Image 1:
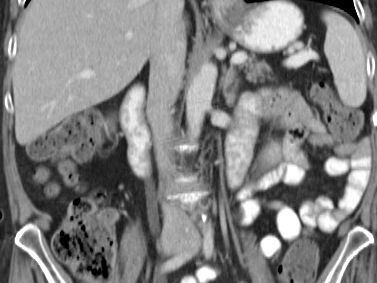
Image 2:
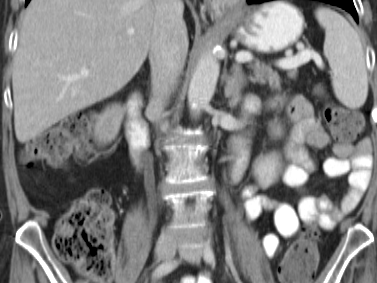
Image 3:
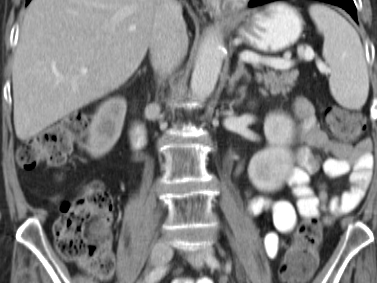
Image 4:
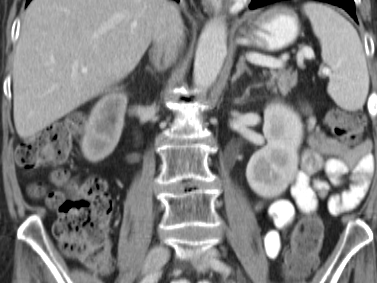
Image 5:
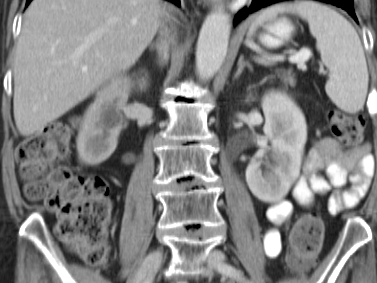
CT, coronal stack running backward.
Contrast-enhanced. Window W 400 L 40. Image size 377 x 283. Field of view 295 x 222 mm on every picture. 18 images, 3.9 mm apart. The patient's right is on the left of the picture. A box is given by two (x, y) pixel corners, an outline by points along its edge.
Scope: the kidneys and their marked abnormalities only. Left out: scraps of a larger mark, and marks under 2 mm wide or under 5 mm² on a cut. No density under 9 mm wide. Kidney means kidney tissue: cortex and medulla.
The left kidney comes into view on image 2. The right kidney comes into view on image 2. On image 4, right kidney (80, 88)-(129, 164) and left kidney (244, 99)-(305, 201). Images 1 to 5: no focal lesion recorded.
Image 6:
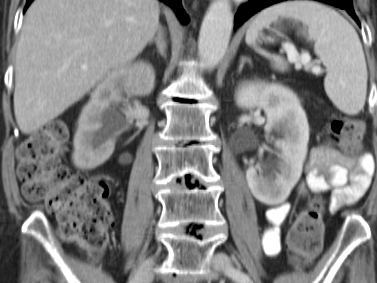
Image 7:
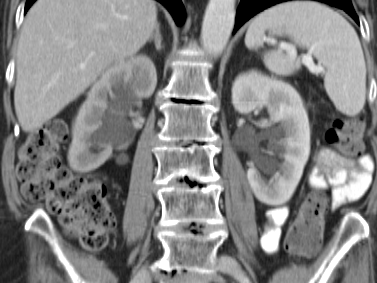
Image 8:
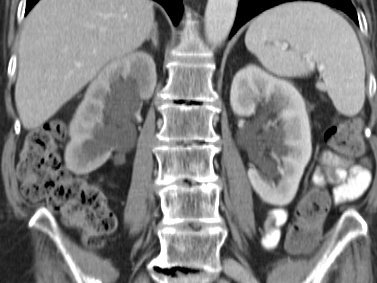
Image 6: right kidney (71, 59)-(157, 172) and left kidney (233, 78)-(312, 208). Images 6 to 8: no focal lesion recorded.
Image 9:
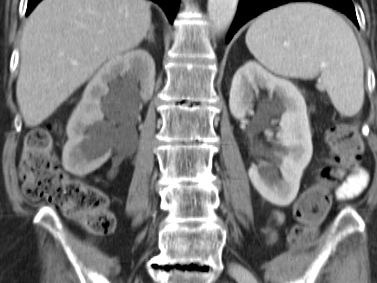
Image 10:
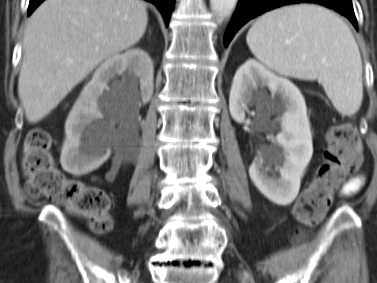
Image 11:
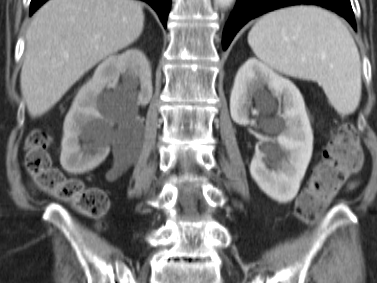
Image 10: right kidney (59, 44)-(156, 178) and left kidney (227, 57)-(315, 208). No focal lesion is marked on images 9 to 11.
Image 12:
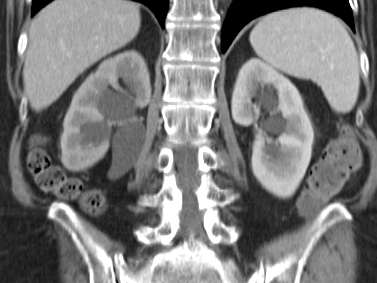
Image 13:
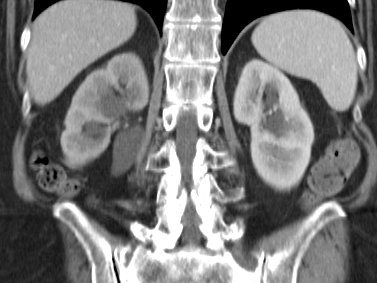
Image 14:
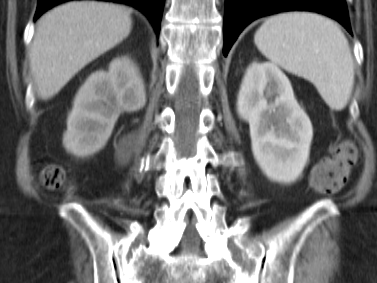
On image 14, right kidney (63, 55)-(148, 159) and left kidney (235, 59)-(315, 185). No focal lesion is marked on images 12 to 14.
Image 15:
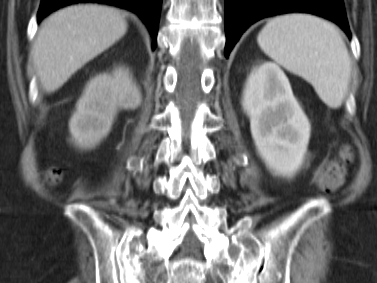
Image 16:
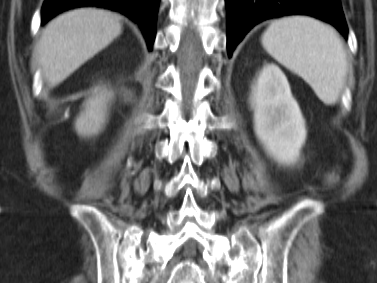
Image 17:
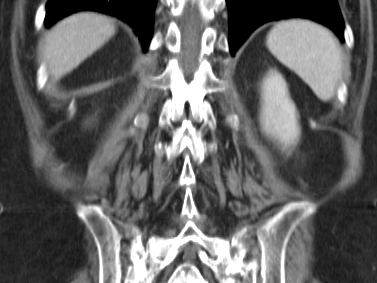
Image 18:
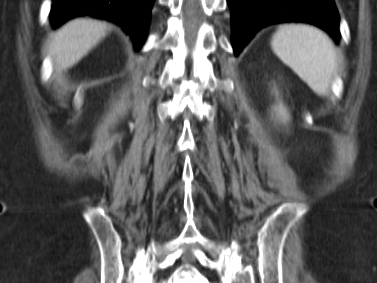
On image 16, right kidney (74, 88)-(115, 138) and left kidney (248, 62)-(308, 167). No focal lesion is marked on images 15 to 18. The right kidney ends on image 16. Left kidney: last seen on image 17.
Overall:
The right kidney measures about 11.5 cm from pole to pole (tissue volume about 120 mL), with no marked focal lesions.
The left kidney measures about 12 cm from pole to pole (tissue volume about 180 mL), with no marked focal lesions.